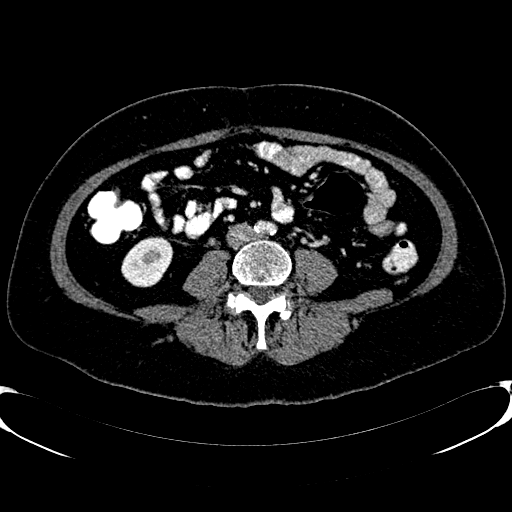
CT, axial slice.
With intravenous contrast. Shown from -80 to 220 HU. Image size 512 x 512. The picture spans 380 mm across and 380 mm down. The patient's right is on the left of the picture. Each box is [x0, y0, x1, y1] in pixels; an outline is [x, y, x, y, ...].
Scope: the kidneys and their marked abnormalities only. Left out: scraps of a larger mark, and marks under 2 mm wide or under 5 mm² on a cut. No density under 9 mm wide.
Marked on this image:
Right kidney tissue: outline [154, 236, 164, 237, 170, 242, 173, 252, 171, 262, 163, 277, 158, 283, 149, 286, 134, 285, 125, 279, 121, 268, 122, 263, 127, 254, 135, 245]; the slice crosses its lower pole. No left kidney on this image.
No abnormality is recorded in the right kidney on this cut.